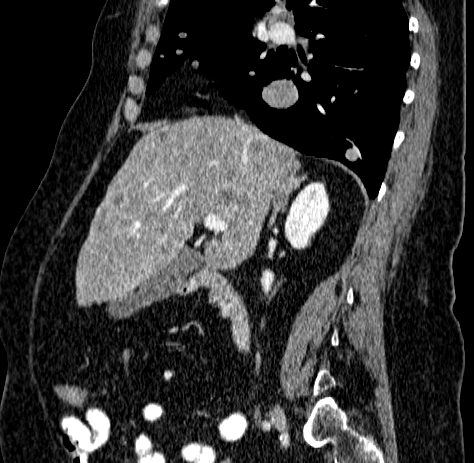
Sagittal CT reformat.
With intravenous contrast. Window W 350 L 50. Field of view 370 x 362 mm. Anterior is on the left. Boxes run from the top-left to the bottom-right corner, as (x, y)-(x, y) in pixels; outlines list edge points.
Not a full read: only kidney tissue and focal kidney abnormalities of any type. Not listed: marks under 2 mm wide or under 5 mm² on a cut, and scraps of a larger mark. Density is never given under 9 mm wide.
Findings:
Right kidney tissue: in two parts, outline (264, 271) (272, 271) (273, 273) (271, 288) (268, 291) (263, 289) (262, 284) (262, 275) and outline (315, 182) (319, 182) (324, 186) (325, 193) (328, 198) (328, 211) (326, 213) (324, 221) (320, 227) (311, 235) (306, 246) (304, 248) (293, 248) (285, 236) (285, 225) (287, 222) (287, 217) (289, 215) (291, 206) (298, 196) (308, 186).
No focal abnormality is marked in the right kidney on this image.